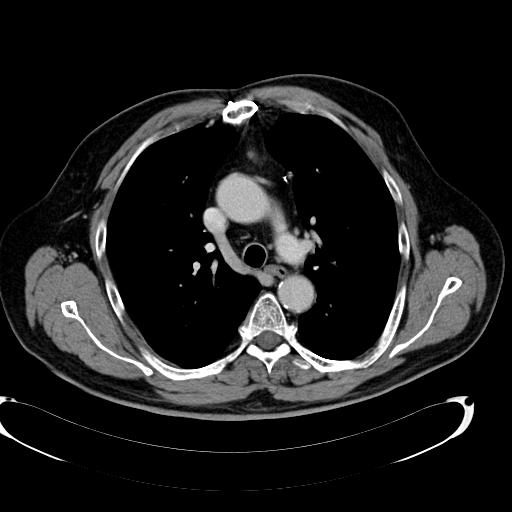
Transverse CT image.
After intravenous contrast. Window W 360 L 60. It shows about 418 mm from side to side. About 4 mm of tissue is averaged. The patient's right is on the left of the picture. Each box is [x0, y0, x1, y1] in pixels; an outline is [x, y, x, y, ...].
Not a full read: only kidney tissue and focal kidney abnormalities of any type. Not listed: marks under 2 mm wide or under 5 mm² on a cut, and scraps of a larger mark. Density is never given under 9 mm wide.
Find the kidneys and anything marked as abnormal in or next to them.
No kidney is on this slice, which lies about 18 cm above the level of the kidneys.